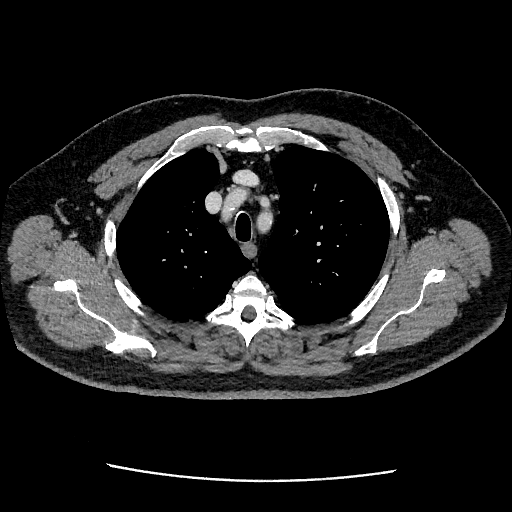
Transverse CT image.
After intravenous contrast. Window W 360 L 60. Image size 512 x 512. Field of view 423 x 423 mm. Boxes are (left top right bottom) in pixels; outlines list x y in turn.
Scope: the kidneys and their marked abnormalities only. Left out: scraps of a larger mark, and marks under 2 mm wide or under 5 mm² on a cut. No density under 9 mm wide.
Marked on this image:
This slice is roughly 22 cm above the level of the kidneys and shows no kidney.